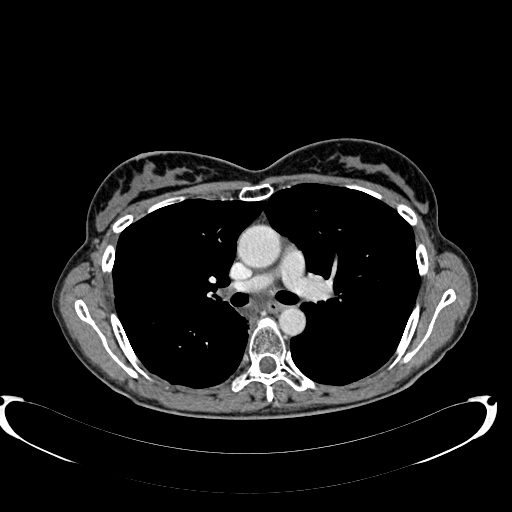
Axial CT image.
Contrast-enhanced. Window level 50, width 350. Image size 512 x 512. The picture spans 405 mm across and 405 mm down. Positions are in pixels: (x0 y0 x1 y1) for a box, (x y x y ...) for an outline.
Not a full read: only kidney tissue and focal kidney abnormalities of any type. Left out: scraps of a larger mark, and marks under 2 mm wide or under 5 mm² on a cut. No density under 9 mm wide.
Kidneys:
This slice is about 16 cm above the level of the kidney and shows no kidney.